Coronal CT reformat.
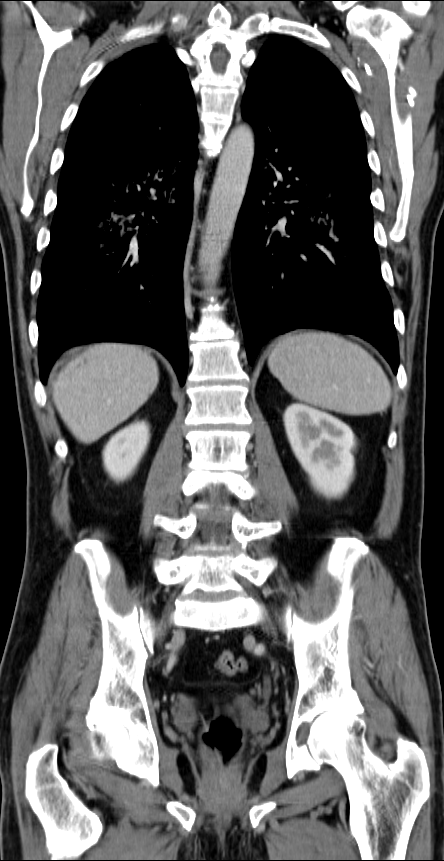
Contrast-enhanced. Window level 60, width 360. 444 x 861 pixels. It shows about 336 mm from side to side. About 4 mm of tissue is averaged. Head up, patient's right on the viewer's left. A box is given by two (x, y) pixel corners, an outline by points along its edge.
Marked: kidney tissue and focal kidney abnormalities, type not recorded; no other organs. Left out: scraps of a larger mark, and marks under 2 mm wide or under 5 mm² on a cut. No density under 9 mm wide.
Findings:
Right kidney (101, 420)-(151, 484). Left kidney tissue: (282, 402)-(359, 500).
- 0.8 x 0.7 cm lesion of the left kidney, lateral part, at (348, 445)-(361, 456).
The right kidney shows no marked lesion here.